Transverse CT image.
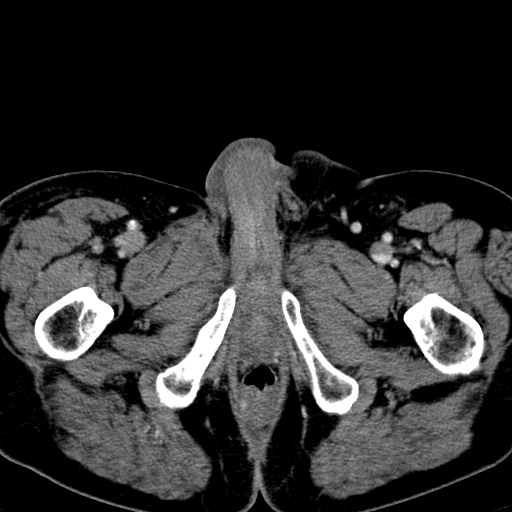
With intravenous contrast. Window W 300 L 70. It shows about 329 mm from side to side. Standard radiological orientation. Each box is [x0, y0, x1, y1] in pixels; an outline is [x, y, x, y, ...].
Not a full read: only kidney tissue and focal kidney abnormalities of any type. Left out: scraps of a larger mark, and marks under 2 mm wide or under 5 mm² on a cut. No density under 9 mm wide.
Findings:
This slice is about 20 cm below the level of the kidneys and shows no kidney.